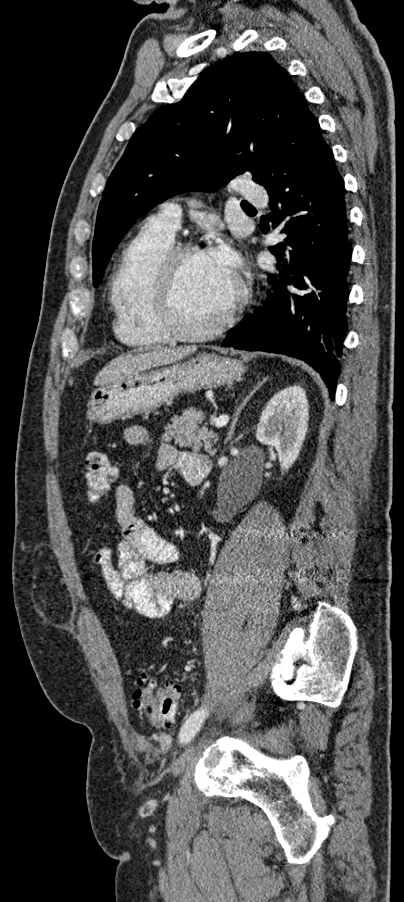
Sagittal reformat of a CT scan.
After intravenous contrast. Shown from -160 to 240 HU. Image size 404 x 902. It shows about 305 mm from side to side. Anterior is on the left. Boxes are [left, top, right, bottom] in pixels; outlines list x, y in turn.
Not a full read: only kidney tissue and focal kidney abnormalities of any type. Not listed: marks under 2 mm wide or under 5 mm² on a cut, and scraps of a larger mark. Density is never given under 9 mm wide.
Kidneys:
Left kidney tissue: outline [293, 385, 299, 385, 305, 390, 306, 399, 308, 401, 308, 424, 298, 458, 292, 466, 283, 470, 280, 466, 279, 459, 275, 452, 258, 440, 256, 436, 256, 427, 265, 406, 272, 397, 280, 390].